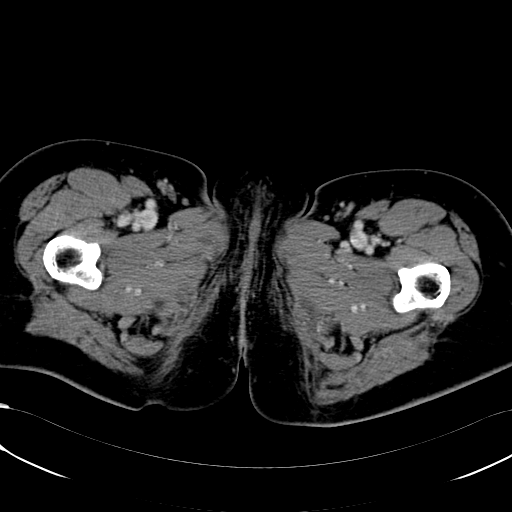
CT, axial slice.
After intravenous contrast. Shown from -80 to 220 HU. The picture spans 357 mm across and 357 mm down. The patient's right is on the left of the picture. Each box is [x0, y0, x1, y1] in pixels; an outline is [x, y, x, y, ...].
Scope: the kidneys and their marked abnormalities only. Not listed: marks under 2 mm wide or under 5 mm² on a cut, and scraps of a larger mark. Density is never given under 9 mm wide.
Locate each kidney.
No kidney is on this slice, which lies roughly 19 cm below the level of the kidneys.
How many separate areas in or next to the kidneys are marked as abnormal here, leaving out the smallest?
None.